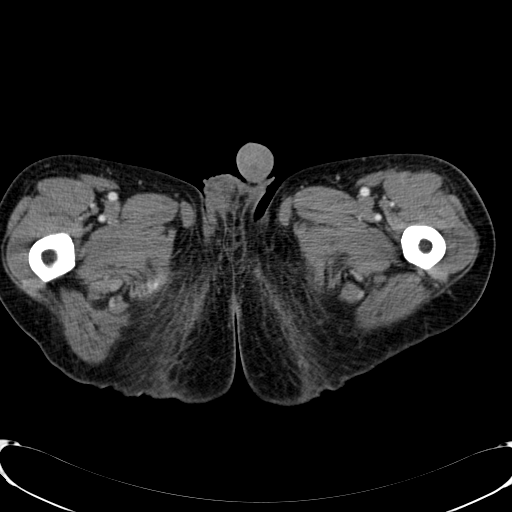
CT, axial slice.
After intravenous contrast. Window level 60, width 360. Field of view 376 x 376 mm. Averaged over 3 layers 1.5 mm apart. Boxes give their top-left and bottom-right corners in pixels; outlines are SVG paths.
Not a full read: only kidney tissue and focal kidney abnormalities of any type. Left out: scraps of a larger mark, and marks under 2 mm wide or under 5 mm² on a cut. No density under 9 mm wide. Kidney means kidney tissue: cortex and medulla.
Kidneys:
No kidney is on this slice, which lies roughly 24 cm below the level of the kidneys.